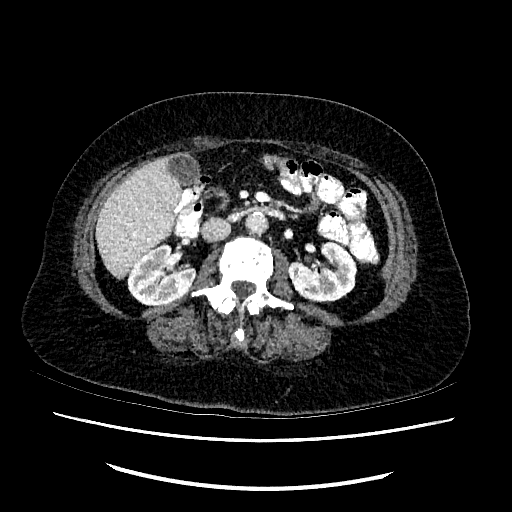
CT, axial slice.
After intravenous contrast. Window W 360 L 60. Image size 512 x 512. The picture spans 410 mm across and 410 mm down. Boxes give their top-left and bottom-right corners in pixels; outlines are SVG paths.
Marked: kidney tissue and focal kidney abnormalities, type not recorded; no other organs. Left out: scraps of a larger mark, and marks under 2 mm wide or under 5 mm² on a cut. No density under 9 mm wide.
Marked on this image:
Right kidney tissue: outline M162 245H169L172 252L171 258L163 269L168 274L178 273L182 269H195L196 277L190 290L181 298L161 306L144 305L143 303L135 299L132 295L128 287V279L140 260Z; the slice crosses its mid portion. Left kidney tissue: outline M325 243H335L350 254L357 267L355 274V285L352 290L341 298L336 299L335 301H314L304 297L295 289L293 282L289 276V266L293 262H299L315 273L319 274L320 271L325 268L332 271L334 267L322 254V247Z; the slice crosses its mid portion.
No focal lesion is recorded in either kidney on this cut.